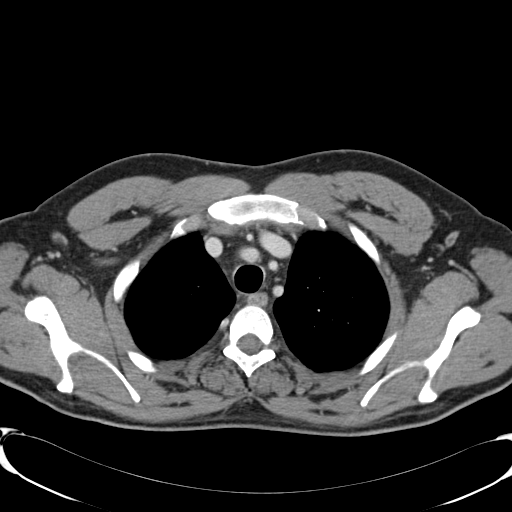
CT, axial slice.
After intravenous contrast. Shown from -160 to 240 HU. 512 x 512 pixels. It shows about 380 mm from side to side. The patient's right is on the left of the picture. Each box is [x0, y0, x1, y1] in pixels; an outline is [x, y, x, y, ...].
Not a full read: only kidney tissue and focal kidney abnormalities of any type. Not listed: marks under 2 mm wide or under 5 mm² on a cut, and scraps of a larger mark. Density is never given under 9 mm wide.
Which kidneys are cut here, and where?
The slice lies above the level of the kidneys, by about 21 cm; no kidney tissue is cut.
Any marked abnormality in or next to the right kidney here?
No.
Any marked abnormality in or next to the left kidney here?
No.